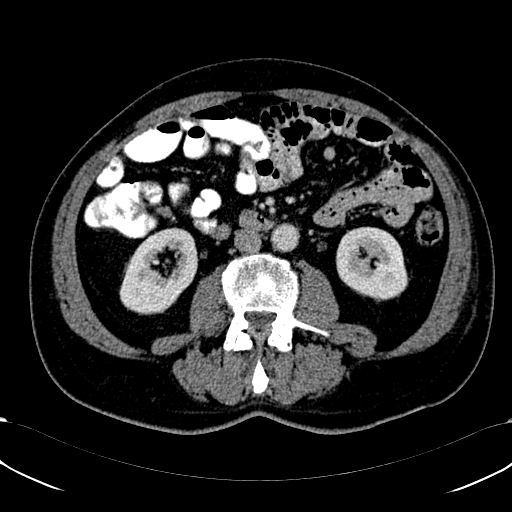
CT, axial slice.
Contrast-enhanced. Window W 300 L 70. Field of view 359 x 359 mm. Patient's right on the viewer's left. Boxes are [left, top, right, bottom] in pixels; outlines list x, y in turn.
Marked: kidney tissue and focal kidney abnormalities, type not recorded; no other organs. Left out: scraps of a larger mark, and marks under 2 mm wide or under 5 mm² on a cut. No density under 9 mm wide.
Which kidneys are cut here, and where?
Right kidney [118, 226, 200, 316]. Left kidney tissue: [335, 225, 410, 301].
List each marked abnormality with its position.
No focal lesion is recorded in either kidney on this cut.